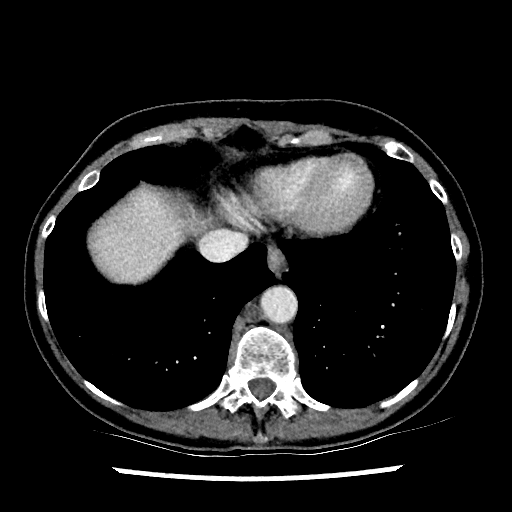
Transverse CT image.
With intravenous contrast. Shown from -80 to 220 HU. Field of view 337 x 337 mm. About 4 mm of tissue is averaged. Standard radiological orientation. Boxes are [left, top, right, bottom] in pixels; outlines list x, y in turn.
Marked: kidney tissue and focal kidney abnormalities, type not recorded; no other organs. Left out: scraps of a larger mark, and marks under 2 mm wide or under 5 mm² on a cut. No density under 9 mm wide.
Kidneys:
This slice is about 3 cm above the level of the kidneys and shows no kidney.